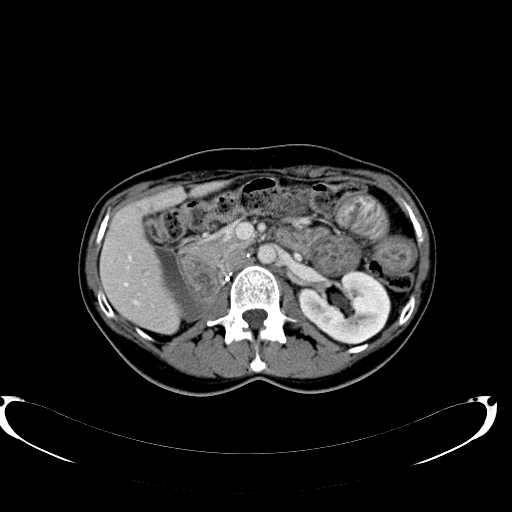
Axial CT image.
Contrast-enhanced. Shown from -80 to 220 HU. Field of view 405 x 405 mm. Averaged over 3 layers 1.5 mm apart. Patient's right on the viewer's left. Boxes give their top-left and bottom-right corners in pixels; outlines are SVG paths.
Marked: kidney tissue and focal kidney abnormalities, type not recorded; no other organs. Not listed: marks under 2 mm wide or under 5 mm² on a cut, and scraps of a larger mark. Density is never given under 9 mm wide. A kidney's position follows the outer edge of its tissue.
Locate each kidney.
The right renal fossa holds no kidney. Left kidney x1=298 y1=271 x2=391 y2=346, at the level of its middle third.
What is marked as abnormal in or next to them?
No focal abnormality is marked in the left kidney on this image.